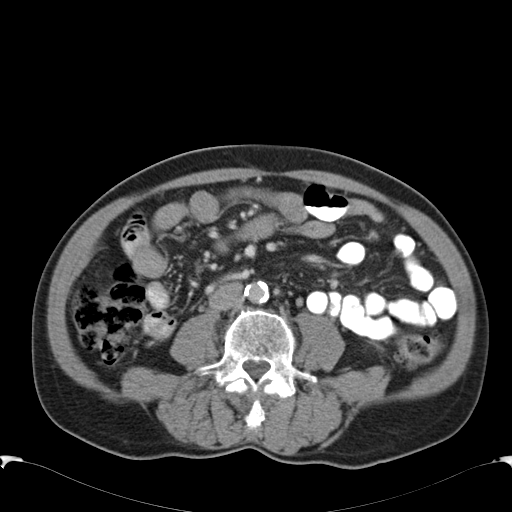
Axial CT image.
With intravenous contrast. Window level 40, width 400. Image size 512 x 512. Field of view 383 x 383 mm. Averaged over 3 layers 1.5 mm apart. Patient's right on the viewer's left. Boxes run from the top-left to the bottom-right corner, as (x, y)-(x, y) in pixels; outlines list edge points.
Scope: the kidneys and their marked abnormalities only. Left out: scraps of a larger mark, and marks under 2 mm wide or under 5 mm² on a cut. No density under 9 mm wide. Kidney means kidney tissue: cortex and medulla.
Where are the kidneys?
The slice lies below the level of the kidneys, by less than 3 cm; no kidney tissue is cut.
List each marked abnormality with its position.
None.